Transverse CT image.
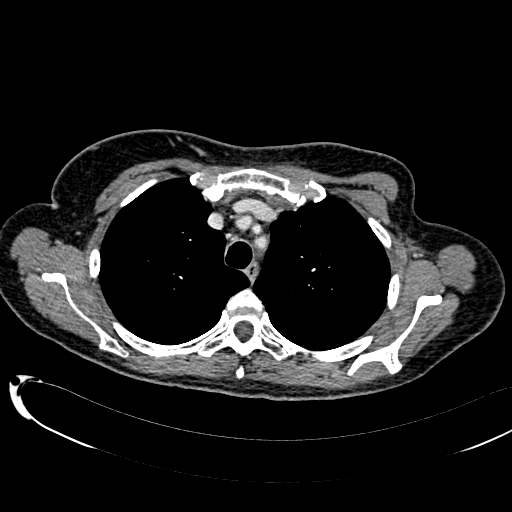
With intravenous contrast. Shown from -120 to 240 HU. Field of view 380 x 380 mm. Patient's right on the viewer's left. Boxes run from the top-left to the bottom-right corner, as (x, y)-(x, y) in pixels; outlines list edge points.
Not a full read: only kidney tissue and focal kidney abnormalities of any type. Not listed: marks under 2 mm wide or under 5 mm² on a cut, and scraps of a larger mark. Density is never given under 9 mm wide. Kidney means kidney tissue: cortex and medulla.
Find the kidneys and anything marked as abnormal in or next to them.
No kidney is on this slice, which lies roughly 20 cm above the level of the kidneys.